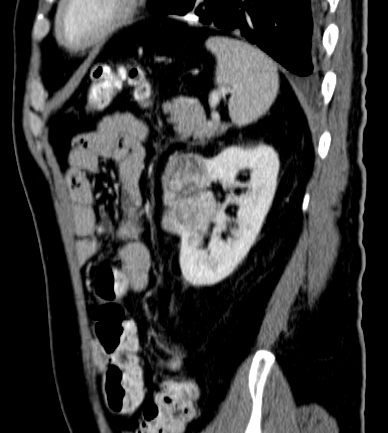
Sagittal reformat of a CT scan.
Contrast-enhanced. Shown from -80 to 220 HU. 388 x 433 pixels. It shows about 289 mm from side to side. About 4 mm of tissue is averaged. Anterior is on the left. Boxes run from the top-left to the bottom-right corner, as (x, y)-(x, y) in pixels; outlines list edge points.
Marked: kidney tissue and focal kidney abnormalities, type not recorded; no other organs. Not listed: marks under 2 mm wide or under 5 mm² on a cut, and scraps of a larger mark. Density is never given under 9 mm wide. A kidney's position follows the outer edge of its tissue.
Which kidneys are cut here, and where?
Left kidney tissue: outline (260, 145) (268, 146) (275, 151) (279, 159) (279, 168) (276, 189) (271, 207) (264, 220) (259, 235) (246, 256) (242, 259) (236, 268) (224, 279) (213, 286) (191, 286) (185, 279) (180, 269) (180, 236) (200, 237) (202, 238) (202, 244) (207, 249) (213, 234) (213, 229) (210, 227) (210, 224) (214, 217) (211, 210) (214, 208) (216, 204) (219, 203) (225, 204) (226, 206) (224, 213) (225, 225) (221, 231) (220, 236) (223, 238) (229, 237) (238, 225) (238, 209) (234, 206) (232, 202) (225, 201) (225, 197) (227, 194) (232, 196) (236, 194) (245, 195) (251, 190) (250, 178) (244, 172) (237, 177) (234, 183) (229, 187) (226, 187) (216, 180) (212, 180) (208, 177) (205, 177) (207, 171) (206, 160) (214, 159) (224, 150) (232, 146) (252, 148).
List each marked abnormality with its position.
66 mm abnormality of the left kidney, anterior part, outline (175, 152) (196, 152) (206, 158) (206, 164) (208, 170) (205, 176) (217, 181) (211, 181) (208, 184) (212, 186) (209, 189) (214, 192) (213, 196) (216, 200) (216, 205) (215, 208) (210, 210) (212, 211) (214, 218) (209, 230) (201, 235) (204, 237) (188, 237) (174, 235) (164, 230) (160, 224) (163, 216) (169, 211) (163, 206) (163, 199) (165, 195) (163, 191) (164, 187) (162, 185) (162, 176) (165, 173) (170, 156); average density 90 HU, darker than the nearby kidney tissue (about 140 HU).